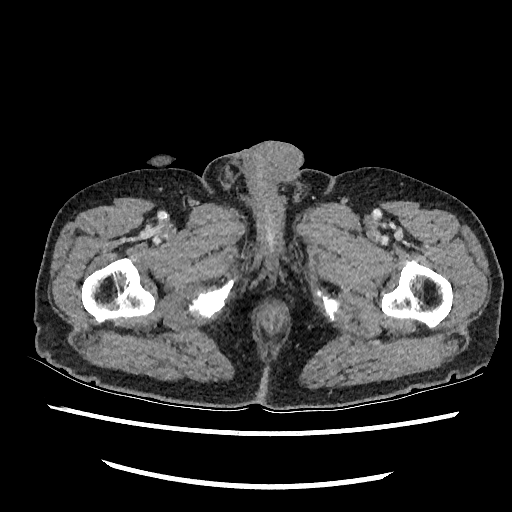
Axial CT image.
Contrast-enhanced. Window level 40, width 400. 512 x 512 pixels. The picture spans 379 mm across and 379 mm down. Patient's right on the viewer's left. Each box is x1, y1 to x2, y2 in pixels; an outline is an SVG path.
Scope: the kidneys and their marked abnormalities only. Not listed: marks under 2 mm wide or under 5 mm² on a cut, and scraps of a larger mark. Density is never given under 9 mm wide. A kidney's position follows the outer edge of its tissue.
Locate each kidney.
This slice is roughly 25 cm below the level of the kidneys and shows no kidney.
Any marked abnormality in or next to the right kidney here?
No.
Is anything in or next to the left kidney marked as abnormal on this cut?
No.